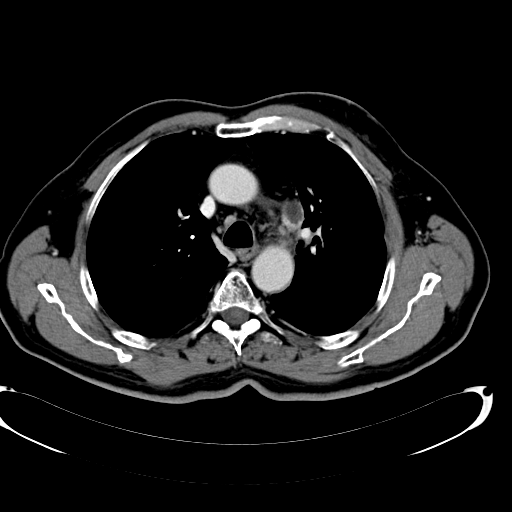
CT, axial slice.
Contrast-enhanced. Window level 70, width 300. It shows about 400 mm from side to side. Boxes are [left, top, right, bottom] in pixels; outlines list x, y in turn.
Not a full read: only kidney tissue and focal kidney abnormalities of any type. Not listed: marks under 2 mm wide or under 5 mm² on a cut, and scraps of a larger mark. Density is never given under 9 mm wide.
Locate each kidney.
The slice lies above the level of the kidney, by roughly 21 cm; no kidney tissue is cut.
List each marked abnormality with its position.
None.